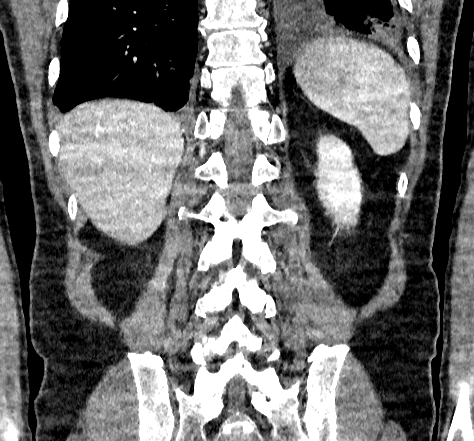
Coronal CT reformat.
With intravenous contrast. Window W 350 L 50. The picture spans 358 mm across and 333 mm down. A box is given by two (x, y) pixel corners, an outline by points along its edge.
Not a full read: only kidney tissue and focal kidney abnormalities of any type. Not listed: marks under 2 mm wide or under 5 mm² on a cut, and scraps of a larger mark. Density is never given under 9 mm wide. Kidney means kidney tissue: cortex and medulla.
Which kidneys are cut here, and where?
No right kidney on this image. The left renal parenchyma is at (315, 136)-(362, 226).
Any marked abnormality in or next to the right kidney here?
No.
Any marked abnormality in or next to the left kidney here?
No. No focal lesion is recorded in the left kidney on this cut.